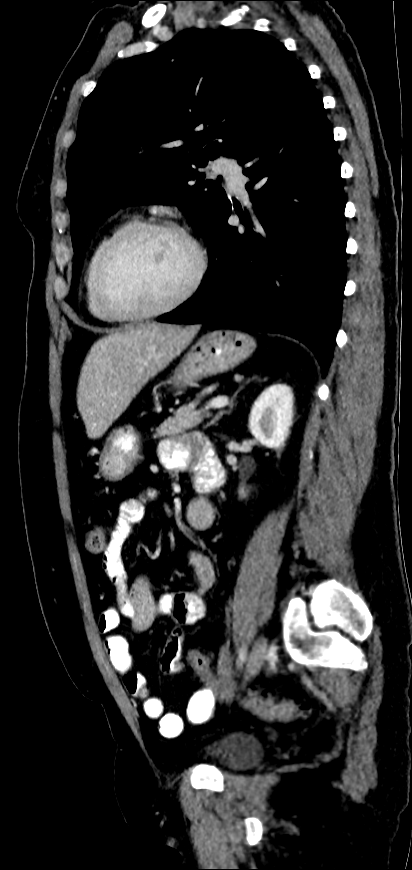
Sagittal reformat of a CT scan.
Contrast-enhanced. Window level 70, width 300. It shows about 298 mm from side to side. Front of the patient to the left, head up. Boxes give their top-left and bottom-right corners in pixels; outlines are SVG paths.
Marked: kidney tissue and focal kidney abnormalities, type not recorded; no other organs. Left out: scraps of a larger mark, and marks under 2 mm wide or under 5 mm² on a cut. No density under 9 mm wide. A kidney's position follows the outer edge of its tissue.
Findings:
Left kidney tissue: x1=247 y1=382 x2=295 y2=450.
The left kidney shows no marked focal lesion here.